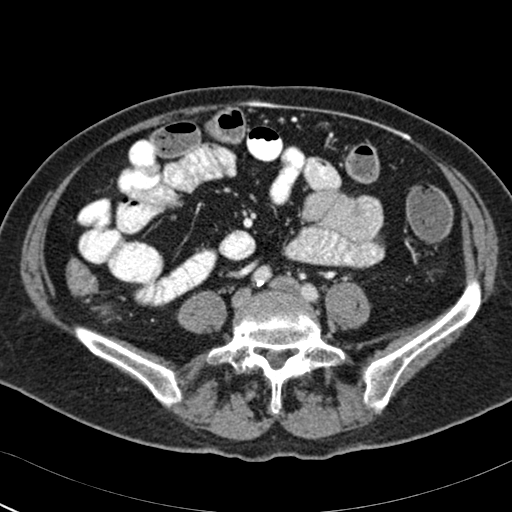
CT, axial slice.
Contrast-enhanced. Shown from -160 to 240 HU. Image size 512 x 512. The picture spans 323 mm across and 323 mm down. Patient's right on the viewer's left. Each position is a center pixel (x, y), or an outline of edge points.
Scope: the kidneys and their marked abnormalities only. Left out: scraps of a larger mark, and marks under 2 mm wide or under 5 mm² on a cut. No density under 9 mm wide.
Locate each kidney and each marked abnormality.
No kidney is on this slice, which lies about 3 cm below the level of the kidneys.